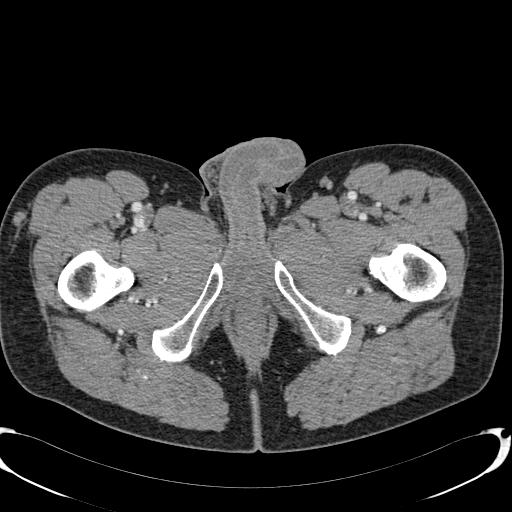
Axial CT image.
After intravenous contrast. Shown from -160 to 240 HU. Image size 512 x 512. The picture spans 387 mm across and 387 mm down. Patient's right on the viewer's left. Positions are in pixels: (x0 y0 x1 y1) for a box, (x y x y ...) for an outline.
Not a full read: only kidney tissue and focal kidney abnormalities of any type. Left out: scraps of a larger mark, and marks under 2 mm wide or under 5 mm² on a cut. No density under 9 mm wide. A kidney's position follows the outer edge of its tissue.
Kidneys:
The slice lies below the level of the kidney, by roughly 28 cm; no kidney tissue is cut.